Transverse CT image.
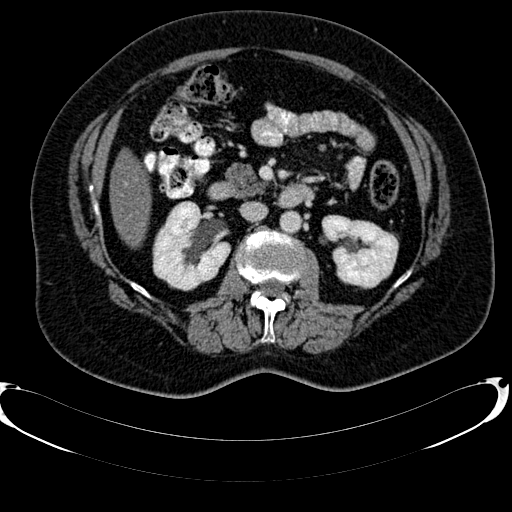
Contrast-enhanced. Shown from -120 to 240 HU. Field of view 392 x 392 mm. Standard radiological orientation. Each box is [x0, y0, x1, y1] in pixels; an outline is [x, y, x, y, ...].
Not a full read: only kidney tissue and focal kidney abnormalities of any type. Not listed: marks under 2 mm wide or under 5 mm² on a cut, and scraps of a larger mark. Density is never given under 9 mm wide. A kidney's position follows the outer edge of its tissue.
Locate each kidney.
The right renal parenchyma is at [151, 200, 232, 292], cut through its middle third. Left kidney tissue: [320, 213, 401, 288].
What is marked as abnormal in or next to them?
No focal abnormality is marked in either kidney on this image.